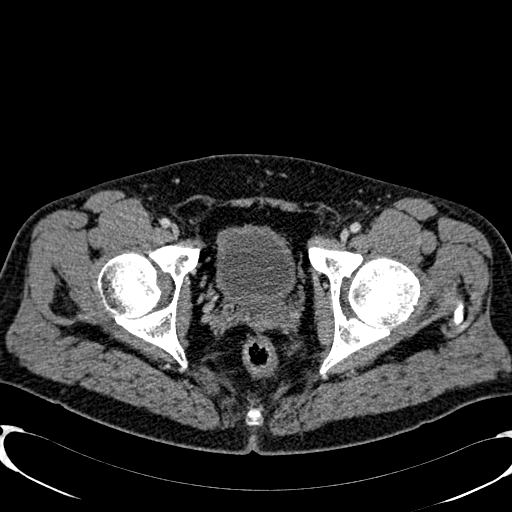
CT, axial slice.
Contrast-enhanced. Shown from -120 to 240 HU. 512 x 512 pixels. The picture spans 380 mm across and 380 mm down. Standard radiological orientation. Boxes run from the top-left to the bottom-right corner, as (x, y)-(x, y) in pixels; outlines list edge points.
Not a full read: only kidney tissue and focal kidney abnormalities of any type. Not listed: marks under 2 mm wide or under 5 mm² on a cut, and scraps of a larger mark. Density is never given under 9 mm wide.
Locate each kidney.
No kidney is on this slice, which lies about 22 cm below the level of the kidneys.
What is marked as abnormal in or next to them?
None.